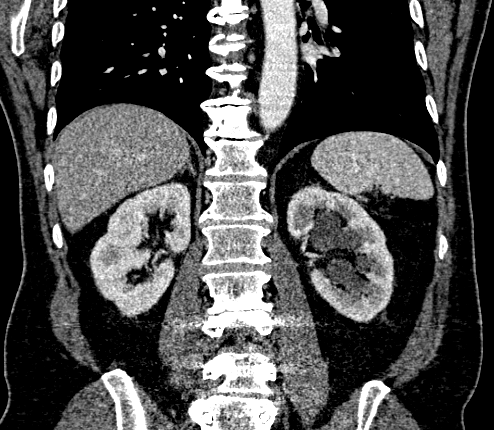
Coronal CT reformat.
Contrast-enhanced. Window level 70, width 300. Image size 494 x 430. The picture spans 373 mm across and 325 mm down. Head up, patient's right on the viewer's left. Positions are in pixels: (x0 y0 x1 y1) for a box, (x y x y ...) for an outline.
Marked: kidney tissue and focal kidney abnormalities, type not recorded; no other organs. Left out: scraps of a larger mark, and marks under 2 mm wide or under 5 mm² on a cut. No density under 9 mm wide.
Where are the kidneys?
Right kidney tissue: outline (173 183 184 186 190 194 190 243 182 252 175 255 171 253 171 247 165 240 165 237 173 229 173 225 176 220 163 209 152 214 141 225 142 232 138 246 143 256 147 260 142 263 139 263 133 269 127 278 127 281 130 284 134 285 140 284 145 279 149 278 153 274 153 269 166 259 173 262 174 276 163 295 151 309 137 315 127 315 121 313 114 302 106 300 97 290 94 283 94 273 89 260 93 247 99 238 106 231 106 226 109 219 119 208 119 206 127 199 135 197 152 188). Left kidney tissue: outline (311 185 318 185 325 190 331 191 333 193 341 193 351 197 365 209 384 233 385 242 392 257 393 263 392 294 386 308 370 322 356 322 338 313 320 295 311 279 311 273 314 270 319 270 325 273 330 280 338 287 348 292 357 294 362 289 367 279 368 265 366 257 359 251 360 246 350 232 345 219 337 213 324 210 314 217 317 222 306 238 300 239 290 231 287 223 287 208 289 202 294 194 302 188 309 187).
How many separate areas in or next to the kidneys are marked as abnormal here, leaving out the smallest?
None.
No abnormality is recorded in either kidney on this cut.